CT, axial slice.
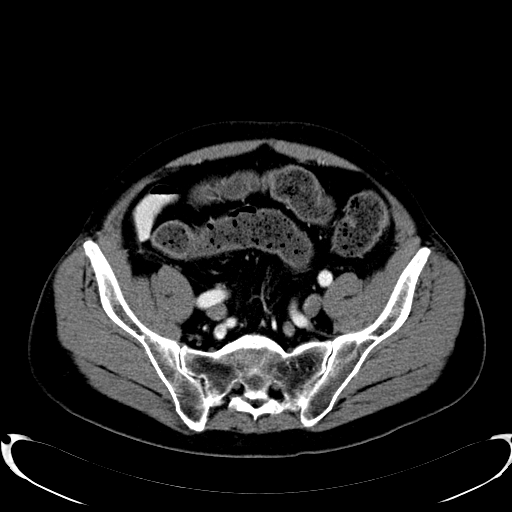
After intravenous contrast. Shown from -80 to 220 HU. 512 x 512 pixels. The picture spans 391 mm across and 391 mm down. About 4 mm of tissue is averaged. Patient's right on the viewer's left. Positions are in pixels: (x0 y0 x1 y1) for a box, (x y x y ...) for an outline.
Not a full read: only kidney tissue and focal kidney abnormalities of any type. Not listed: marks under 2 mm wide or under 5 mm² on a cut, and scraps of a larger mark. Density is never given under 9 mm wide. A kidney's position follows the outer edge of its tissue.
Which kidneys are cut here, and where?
No kidney is on this slice, which lies roughly 8 cm below the level of the kidney.
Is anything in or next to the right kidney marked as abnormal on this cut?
No.
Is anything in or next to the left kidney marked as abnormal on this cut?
No.